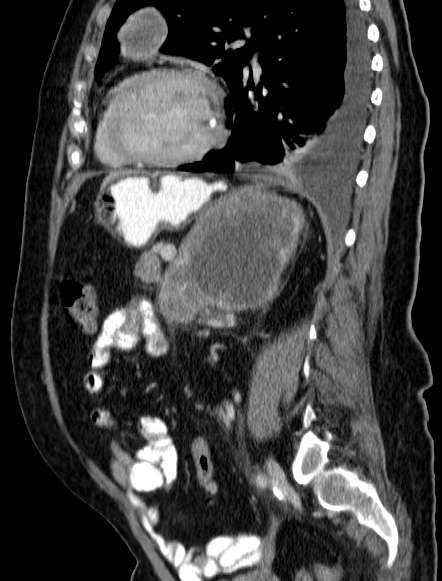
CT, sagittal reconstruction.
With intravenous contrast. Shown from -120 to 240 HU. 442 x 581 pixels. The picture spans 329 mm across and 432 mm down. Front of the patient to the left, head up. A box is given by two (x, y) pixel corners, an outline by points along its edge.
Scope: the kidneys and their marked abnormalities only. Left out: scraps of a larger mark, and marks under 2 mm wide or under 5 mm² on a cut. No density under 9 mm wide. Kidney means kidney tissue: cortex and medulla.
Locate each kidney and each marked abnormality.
No left kidney tissue is outlined on this cut, only the mass.
[{"finding": "mass next to the left kidney", "size": "131 mm", "density": "mean about 40 HU", "notes": "more likely adrenal than renal", "location": "outline (239, 187) (252, 187) (255, 189) (266, 190) (270, 193) (273, 193) (281, 197) (289, 198) (298, 204) (301, 212) (302, 226) (296, 248) (285, 262) (278, 281) (274, 285) (261, 306) (249, 309) (218, 309) (214, 305) (208, 304) (188, 324) (166, 322) (163, 318) (157, 294) (164, 275) (179, 252) (180, 245) (193, 224) (205, 210) (229, 197) (229, 194)"}]